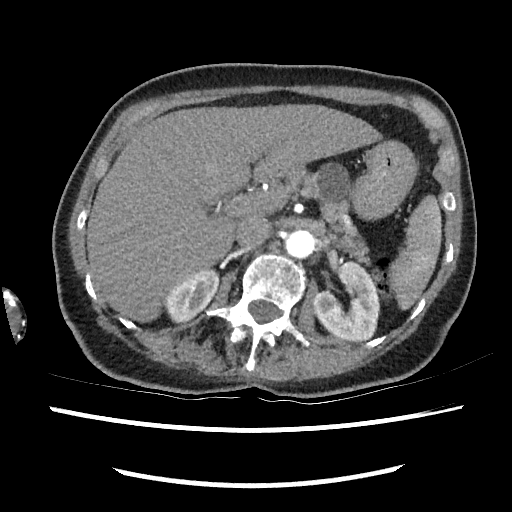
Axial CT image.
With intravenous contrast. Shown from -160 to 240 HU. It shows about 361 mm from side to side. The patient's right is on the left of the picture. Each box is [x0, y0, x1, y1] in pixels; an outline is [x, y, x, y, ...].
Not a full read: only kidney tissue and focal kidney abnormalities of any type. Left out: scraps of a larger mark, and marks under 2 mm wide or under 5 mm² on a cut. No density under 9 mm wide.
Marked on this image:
Right kidney tissue: outline [211, 271, 218, 274, 219, 276, 219, 284, 211, 301, 198, 315, 192, 318, 188, 318, 187, 318, 190, 319, 189, 321, 176, 322, 176, 320, 171, 317, 167, 306, 169, 297, 174, 289, 186, 280]; the slice crosses its upper pole. Left kidney tissue: outline [348, 262, 359, 264, 358, 265, 364, 269, 365, 272, 370, 276, 376, 288, 379, 299, 379, 313, 375, 333, 369, 340, 365, 341, 347, 341, 337, 337, 326, 329, 318, 320, 314, 312, 316, 296, 321, 293, 331, 294, 336, 299, 336, 302, 338, 304, 342, 304, 346, 313, 350, 310, 350, 304, 353, 299, 357, 296, 350, 288, 347, 288, 340, 277, 341, 267, 344, 263]; the slice crosses its interpolar region.
No focal abnormality is recorded in either kidney on this cut.